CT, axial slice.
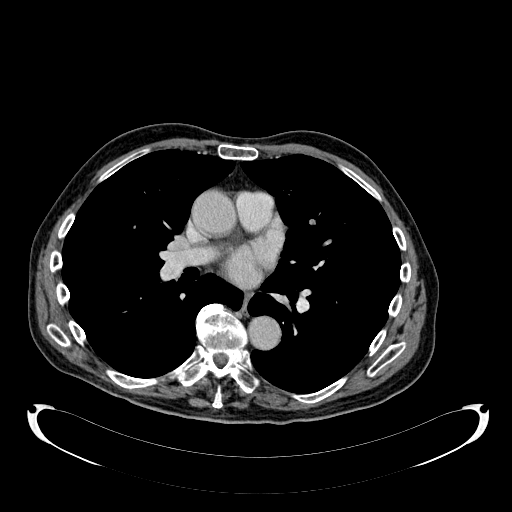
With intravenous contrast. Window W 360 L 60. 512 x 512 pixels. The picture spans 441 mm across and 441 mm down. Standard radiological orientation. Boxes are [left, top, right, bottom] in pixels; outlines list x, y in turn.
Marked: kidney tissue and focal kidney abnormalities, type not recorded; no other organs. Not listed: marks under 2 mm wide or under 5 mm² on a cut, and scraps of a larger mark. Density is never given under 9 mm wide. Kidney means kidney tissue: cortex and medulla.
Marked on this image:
This slice is about 12 cm above the level of the kidneys and shows no kidney.